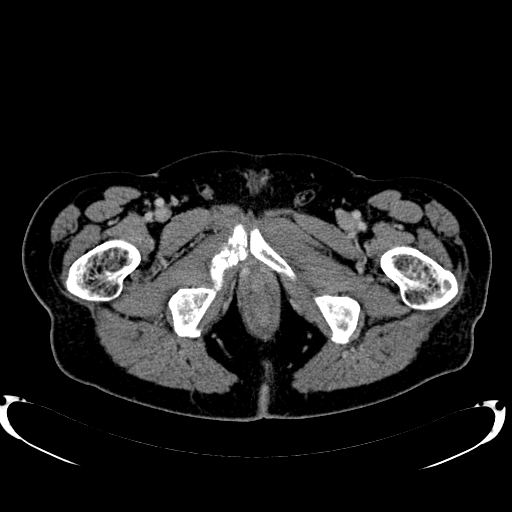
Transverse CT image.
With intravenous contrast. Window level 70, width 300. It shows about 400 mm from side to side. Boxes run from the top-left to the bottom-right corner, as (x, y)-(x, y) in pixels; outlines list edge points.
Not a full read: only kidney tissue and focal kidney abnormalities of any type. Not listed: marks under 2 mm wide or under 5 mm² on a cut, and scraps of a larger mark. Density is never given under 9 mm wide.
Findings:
This slice is roughly 21 cm below the level of the kidneys and shows no kidney.